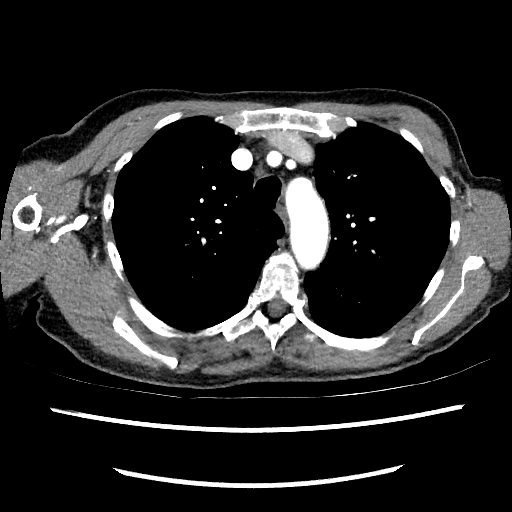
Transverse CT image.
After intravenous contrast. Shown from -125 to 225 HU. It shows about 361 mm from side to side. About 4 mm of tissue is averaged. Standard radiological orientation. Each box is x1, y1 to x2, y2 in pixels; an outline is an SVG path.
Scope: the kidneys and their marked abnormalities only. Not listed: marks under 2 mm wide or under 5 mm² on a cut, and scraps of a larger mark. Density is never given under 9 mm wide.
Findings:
No kidney is on this slice, which lies roughly 16 cm above the level of the kidneys.